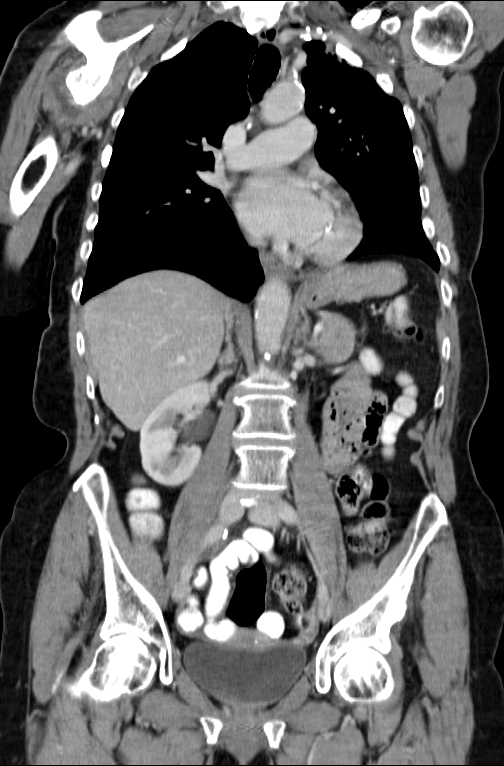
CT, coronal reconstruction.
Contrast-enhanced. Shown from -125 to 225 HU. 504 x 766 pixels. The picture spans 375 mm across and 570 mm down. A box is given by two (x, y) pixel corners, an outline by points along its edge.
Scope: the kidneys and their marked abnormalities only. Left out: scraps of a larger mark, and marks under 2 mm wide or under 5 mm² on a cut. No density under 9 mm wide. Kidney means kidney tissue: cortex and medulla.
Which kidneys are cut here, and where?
Right kidney (138, 380)-(213, 487). No left kidney on this image.
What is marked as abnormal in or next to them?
The right kidney shows no marked lesion here.